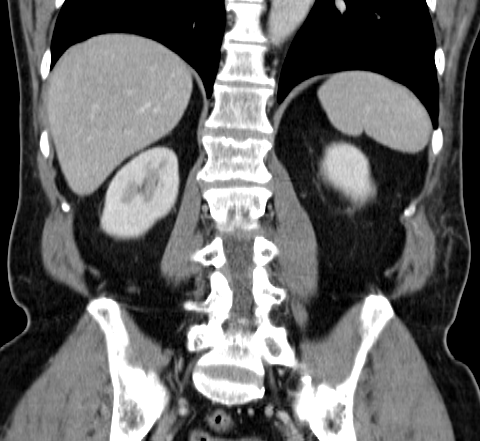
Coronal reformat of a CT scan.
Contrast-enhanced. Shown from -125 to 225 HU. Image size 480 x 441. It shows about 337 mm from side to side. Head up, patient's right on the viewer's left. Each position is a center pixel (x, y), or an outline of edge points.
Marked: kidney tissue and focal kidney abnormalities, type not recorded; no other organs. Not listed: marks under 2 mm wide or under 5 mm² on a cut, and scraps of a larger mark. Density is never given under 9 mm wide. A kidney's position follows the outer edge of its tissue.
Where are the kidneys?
Right kidney tissue: outline (158, 145) (168, 147) (177, 157) (178, 192) (172, 208) (144, 235) (138, 238) (122, 239) (109, 234) (104, 230) (102, 226) (102, 215) (105, 208) (106, 195) (112, 180) (118, 172) (133, 158). Left kidney tissue: outline (337, 143) (349, 144) (357, 148) (367, 159) (370, 169) (370, 175) (373, 182) (374, 193) (366, 201) (352, 201) (344, 193) (330, 184) (323, 175) (322, 162) (326, 150) (333, 144).
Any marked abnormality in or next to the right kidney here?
No. No abnormality is recorded in the right kidney on this cut.
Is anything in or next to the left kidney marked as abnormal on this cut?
No. No abnormality is recorded in the left kidney on this cut.